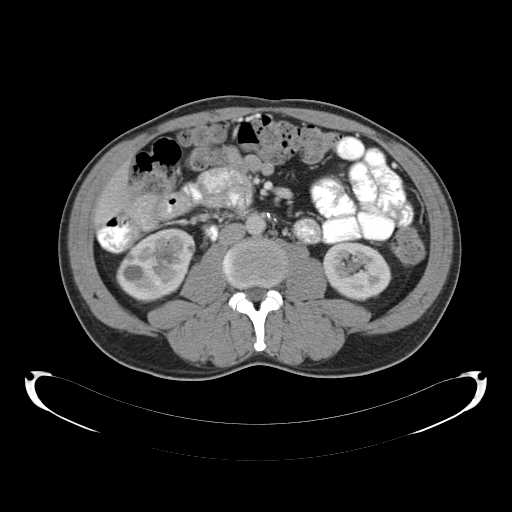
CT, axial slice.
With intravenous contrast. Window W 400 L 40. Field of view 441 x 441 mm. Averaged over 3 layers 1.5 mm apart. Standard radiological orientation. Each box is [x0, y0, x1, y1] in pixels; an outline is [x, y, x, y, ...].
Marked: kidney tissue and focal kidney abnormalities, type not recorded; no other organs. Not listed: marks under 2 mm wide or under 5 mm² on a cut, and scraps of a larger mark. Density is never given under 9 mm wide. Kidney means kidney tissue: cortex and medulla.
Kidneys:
Right kidney [116, 227, 196, 303]; the slice crosses its lower third. The left renal parenchyma is at [322, 241, 393, 302], cut through its lower third.
17 mm focal abnormality of the right kidney, lateral part, at [123, 264, 144, 282]; average density 20 HU, lower than the kidney tissue beside it (about 110 HU).
The right kidney has a focal abnormality of 8 mm, medial part, at [187, 243, 198, 253].
The left kidney shows no marked focal abnormality here.